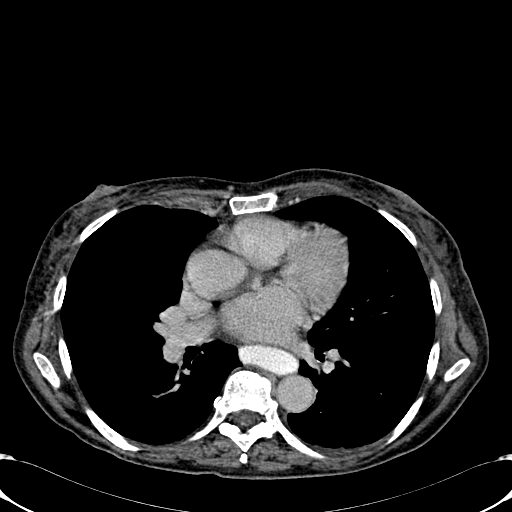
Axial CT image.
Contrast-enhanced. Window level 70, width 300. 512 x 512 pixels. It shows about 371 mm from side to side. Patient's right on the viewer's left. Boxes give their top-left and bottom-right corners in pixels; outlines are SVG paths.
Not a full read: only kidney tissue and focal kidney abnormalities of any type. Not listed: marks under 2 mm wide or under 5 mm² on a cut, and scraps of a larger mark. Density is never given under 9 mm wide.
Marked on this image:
The slice lies above the level of the kidneys, by roughly 16 cm; no kidney tissue is cut.